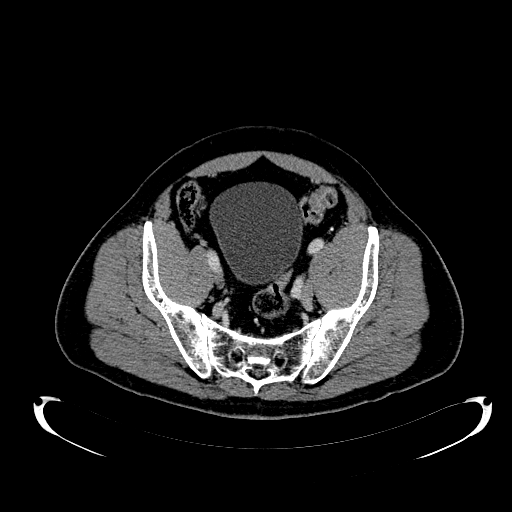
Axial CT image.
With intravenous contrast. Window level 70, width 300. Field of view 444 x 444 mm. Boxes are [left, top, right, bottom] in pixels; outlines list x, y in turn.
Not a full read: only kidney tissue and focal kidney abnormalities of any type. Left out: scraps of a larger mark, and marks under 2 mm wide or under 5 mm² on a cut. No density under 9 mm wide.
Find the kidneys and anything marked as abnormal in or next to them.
The slice lies below the level of the kidneys, by roughly 10 cm; no kidney tissue is cut.